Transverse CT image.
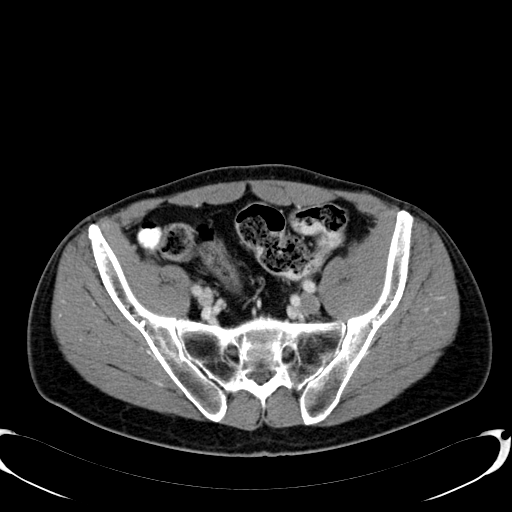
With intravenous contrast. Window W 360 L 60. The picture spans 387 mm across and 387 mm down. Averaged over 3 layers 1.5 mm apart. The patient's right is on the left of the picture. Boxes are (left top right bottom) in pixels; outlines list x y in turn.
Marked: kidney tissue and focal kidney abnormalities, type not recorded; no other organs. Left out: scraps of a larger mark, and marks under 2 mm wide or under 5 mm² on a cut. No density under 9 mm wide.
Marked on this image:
No kidney is on this slice, which lies roughly 14 cm below the level of the kidney.